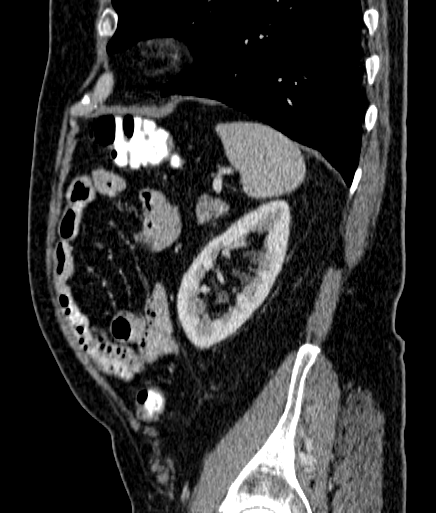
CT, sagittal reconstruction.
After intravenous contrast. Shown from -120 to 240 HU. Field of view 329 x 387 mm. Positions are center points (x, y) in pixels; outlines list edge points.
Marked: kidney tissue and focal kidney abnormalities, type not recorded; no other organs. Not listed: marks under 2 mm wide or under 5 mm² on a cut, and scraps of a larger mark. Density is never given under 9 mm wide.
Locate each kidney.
Left kidney tissue: outline (274, 199) (284, 199) (288, 203) (290, 211) (288, 246) (286, 248) (286, 255) (281, 270) (274, 280) (264, 302) (257, 308) (257, 310) (234, 334) (232, 334) (229, 338) (226, 338) (211, 348) (199, 350) (193, 346) (193, 344) (185, 334) (184, 329) (181, 326) (179, 313) (177, 310) (177, 295) (179, 293) (181, 281) (197, 255) (211, 239) (213, 239) (217, 235) (221, 235) (237, 219) (246, 215) (249, 211) (252, 211) (264, 203) (267, 203).
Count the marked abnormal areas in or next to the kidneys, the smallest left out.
None.
No abnormality is recorded in the left kidney on this cut.